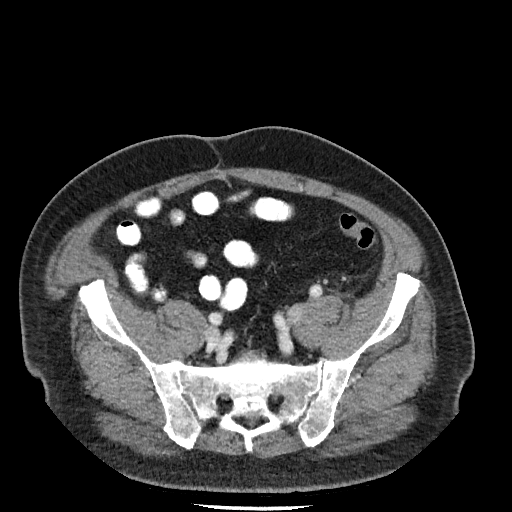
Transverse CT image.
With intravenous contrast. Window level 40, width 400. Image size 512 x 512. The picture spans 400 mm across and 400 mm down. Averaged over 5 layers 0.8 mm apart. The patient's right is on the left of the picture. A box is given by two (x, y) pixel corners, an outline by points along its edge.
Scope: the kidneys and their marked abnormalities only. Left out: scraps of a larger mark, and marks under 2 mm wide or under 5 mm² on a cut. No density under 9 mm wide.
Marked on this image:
No kidney is on this slice, which lies roughly 7 cm below the level of the kidney.